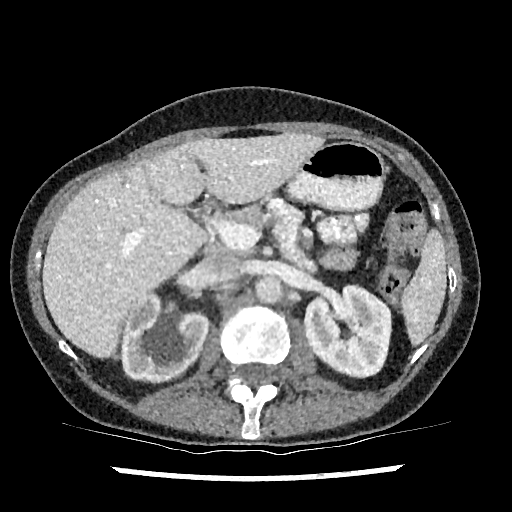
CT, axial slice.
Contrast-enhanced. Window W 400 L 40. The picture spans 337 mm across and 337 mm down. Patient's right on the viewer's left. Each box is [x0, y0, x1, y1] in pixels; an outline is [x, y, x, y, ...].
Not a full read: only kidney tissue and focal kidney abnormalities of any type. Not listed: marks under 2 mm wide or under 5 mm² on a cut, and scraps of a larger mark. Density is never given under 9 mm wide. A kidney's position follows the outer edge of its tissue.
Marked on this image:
The right renal parenchyma is at [120, 293, 210, 386]. The left renal parenchyma is at [303, 284, 394, 380]; the slice crosses its interpolar region.
No focal abnormality is recorded in either kidney on this cut.